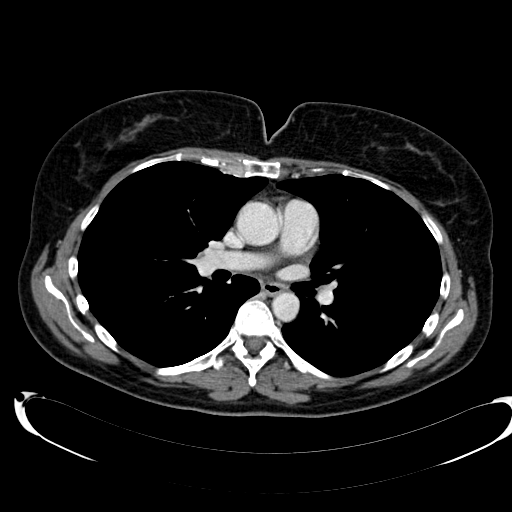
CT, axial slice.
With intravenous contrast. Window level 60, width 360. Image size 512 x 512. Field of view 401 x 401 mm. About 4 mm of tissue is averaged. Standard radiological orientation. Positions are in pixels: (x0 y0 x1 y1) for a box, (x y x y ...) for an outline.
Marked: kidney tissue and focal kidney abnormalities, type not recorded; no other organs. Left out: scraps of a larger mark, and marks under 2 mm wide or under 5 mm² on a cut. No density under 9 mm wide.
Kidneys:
The slice lies above the level of the kidneys, by about 15 cm; no kidney tissue is cut.